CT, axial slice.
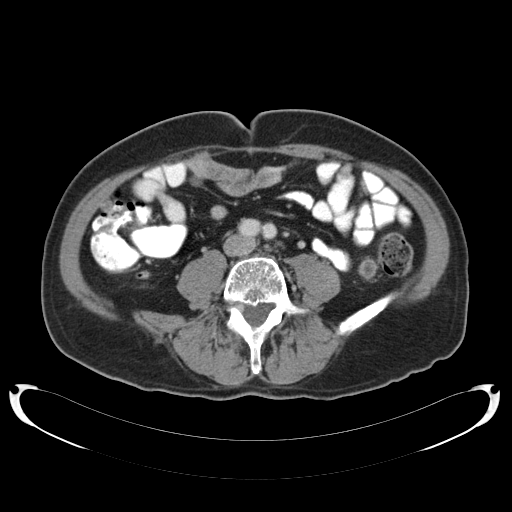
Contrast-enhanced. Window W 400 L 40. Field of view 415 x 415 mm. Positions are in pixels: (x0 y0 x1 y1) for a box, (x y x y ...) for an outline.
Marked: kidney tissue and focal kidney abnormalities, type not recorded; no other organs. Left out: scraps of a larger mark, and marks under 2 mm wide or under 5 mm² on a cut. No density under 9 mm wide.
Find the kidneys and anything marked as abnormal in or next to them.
No kidney is on this slice, which lies about 3 cm below the level of the kidneys.